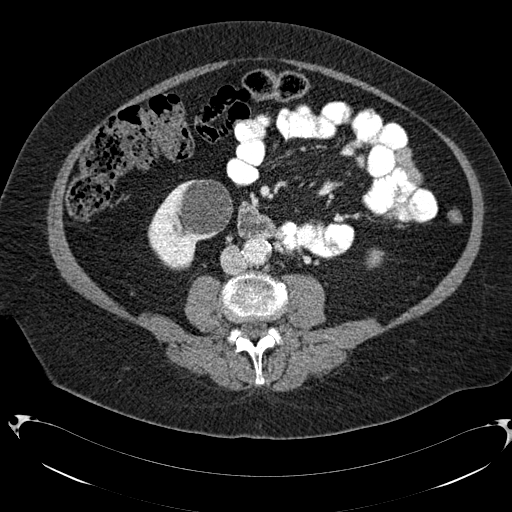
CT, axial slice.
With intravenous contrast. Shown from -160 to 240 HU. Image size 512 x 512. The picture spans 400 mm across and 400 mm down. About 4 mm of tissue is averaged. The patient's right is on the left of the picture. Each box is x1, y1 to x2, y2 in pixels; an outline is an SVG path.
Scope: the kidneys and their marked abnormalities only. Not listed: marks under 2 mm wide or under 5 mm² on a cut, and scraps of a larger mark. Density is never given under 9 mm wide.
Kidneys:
Right kidney tissue: outline M192 180L196 181L186 190L183 194L182 199L179 200L180 214L185 225L191 231L198 234H209L219 230L220 232L210 238L197 241L194 245V255L190 264L187 267L174 268L170 267L162 261L153 248L149 234L153 219L161 206L164 204L166 198L180 185Z. Left kidney tissue: x1=367 y1=249 x2=383 y2=267.
43 x 41 mm lesion of the right kidney, anteromedial part, outline M198 181H211L222 185L227 190L231 200L232 212L229 220L220 230L214 233L197 234L190 231L185 226L180 215L179 199L180 202L183 193L186 189L191 184Z; mean about 10 HU, close to water in density, lower than the kidney tissue beside it (about 150 HU).